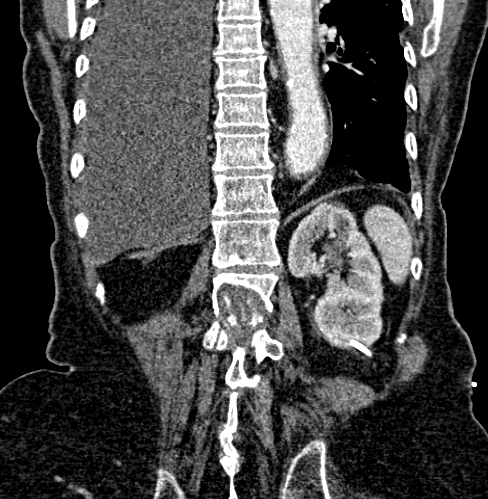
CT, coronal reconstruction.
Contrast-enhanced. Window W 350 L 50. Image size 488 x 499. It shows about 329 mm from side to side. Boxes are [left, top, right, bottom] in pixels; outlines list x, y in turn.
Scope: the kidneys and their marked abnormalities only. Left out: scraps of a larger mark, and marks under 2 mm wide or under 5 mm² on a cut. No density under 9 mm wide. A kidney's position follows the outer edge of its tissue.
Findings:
The right kidney is absent. Left kidney tissue: outline [321, 204, 339, 204, 352, 213, 358, 225, 358, 229, 367, 240, 380, 267, 381, 286, 383, 288, 383, 303, 381, 305, 380, 310, 381, 332, 377, 339, 365, 347, 349, 349, 336, 348, 331, 346, 323, 337, 315, 322, 315, 308, 326, 292, 326, 283, 328, 281, 328, 275, 337, 274, 342, 279, 346, 279, 349, 276, 349, 263, 347, 261, 346, 251, 342, 243, 337, 239, 332, 238, 328, 230, 326, 229, 318, 238, 315, 239, 315, 242, 312, 247, 312, 250, 316, 254, 316, 260, 322, 263, 322, 267, 324, 271, 320, 275, 314, 274, 311, 277, 296, 277, 292, 274, 289, 268, 288, 249, 295, 229, 308, 215].
- The left kidney has a focal abnormality of 14 by 10 mm, lateral upper pole, at [332, 214, 352, 234]; about 20 HU inside, hypodense to the adjacent parenchyma (110 HU).